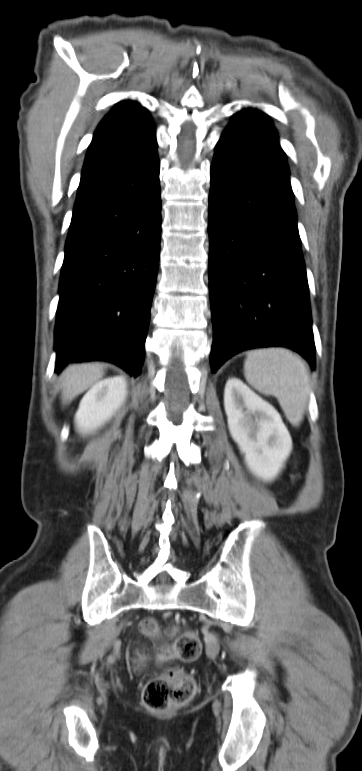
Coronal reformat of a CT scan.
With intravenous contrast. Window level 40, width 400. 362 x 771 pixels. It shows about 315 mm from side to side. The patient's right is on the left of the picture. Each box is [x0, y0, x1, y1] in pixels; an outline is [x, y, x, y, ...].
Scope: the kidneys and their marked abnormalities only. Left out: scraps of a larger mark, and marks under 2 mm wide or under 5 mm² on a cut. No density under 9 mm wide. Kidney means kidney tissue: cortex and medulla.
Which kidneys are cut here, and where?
Right kidney tissue: [74, 374, 129, 436]. Left kidney [222, 375, 294, 484].
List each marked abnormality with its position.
No focal abnormality is recorded in either kidney on this cut.